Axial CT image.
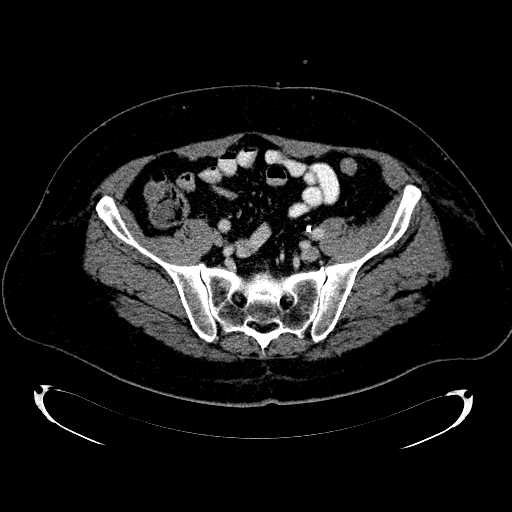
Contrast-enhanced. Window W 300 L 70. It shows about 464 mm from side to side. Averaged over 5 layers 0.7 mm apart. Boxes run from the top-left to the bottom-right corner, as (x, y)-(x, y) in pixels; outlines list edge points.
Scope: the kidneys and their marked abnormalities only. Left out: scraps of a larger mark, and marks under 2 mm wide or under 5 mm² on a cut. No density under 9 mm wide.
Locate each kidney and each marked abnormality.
No kidney is on this slice, which lies about 10 cm below the level of the kidneys.